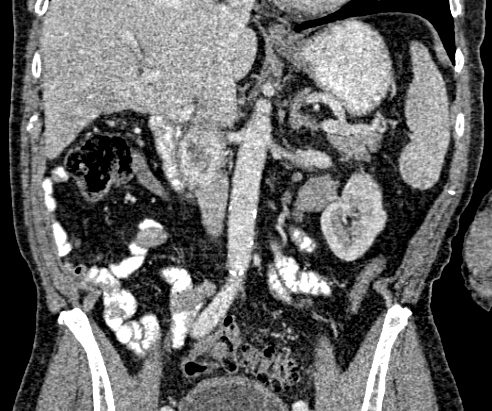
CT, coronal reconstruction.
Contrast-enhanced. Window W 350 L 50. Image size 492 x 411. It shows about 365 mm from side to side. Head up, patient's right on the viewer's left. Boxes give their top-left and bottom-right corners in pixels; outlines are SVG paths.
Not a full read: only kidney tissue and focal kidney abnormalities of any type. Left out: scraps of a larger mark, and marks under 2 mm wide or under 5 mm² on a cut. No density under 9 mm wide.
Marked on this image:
The right renal parenchyma is at x1=178 y1=127 x2=227 y2=188, as outlined; it is close to the midline and possibly not kidney. The left renal parenchyma is at x1=319 y1=172 x2=389 y2=264.
No focal abnormality is marked in either kidney on this image.